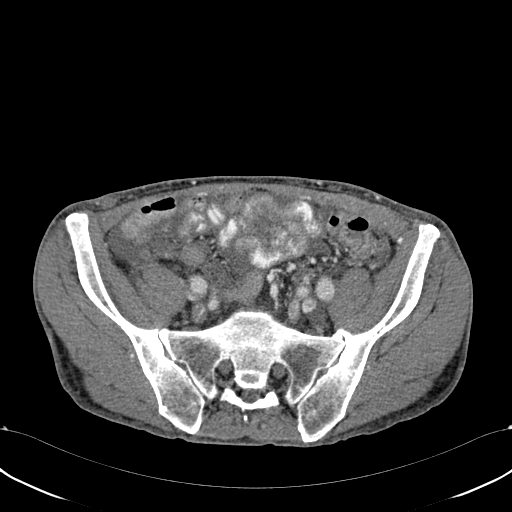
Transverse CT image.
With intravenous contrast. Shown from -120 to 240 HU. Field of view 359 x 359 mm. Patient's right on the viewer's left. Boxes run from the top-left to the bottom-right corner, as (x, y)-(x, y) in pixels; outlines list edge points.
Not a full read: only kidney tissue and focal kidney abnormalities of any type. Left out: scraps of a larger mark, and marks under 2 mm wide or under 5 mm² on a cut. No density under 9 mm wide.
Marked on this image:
No kidney is on this slice, which lies roughly 7 cm below the level of the kidney.